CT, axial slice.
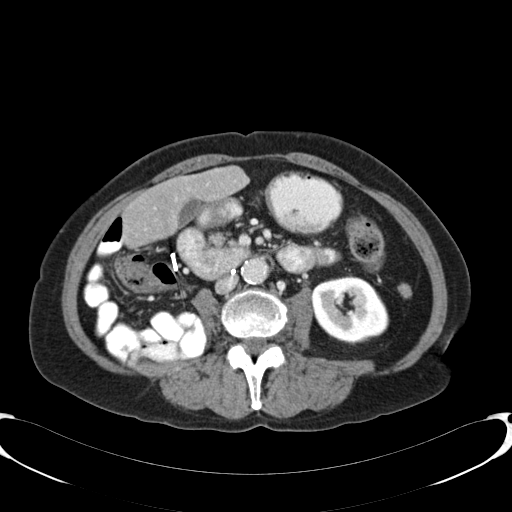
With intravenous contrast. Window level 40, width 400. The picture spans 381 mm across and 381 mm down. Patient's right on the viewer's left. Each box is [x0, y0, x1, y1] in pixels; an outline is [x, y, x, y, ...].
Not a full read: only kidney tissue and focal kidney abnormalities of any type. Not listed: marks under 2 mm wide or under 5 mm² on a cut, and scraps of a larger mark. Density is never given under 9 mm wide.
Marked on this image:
The right renal fossa holds no kidney. Left kidney [311, 275, 389, 345].
No focal abnormality is marked in the left kidney on this image.